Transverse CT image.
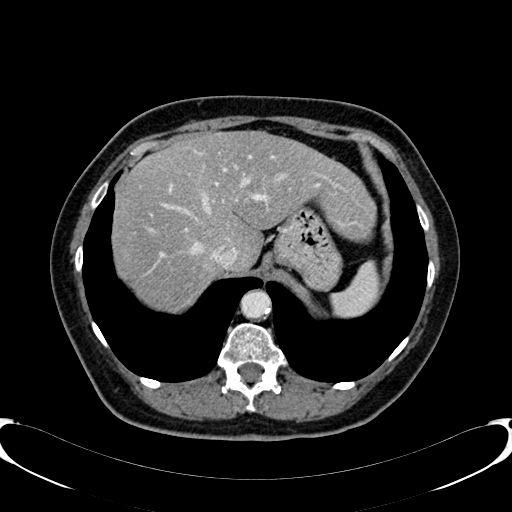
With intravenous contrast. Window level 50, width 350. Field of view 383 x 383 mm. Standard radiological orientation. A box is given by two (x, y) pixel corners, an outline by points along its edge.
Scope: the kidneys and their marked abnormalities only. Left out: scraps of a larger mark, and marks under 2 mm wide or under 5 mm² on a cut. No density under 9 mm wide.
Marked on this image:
The slice lies above the level of the kidneys, by roughly 3 cm; no kidney tissue is cut.